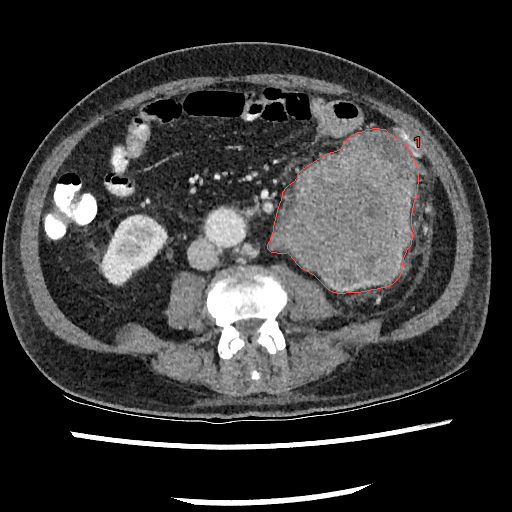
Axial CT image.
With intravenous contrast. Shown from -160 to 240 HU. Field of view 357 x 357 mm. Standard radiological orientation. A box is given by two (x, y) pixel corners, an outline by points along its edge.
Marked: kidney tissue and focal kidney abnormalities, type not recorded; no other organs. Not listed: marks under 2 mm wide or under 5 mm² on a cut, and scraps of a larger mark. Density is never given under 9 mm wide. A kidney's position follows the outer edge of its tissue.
The right renal parenchyma is at (98, 213)-(170, 287), at the level of its lower third. On the left, this cut meets only the abnormality; it joins the kidney tissue on other slices.
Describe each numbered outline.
1. The left kidney has an abnormality of 119 mm, about 60 HU inside.